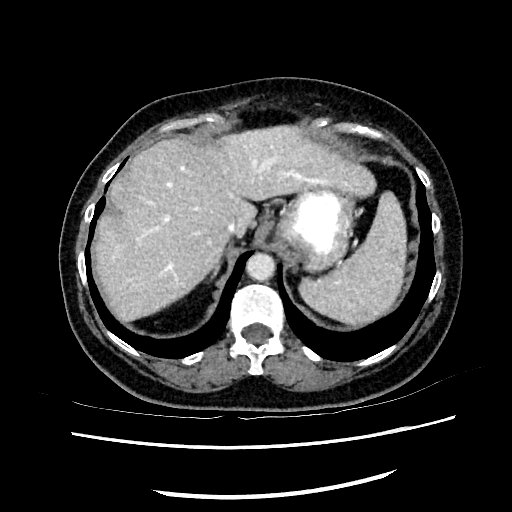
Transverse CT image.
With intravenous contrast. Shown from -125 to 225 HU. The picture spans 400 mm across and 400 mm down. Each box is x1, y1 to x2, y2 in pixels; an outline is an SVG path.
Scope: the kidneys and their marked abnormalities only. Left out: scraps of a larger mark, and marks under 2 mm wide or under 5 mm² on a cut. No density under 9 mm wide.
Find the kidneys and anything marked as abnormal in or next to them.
No kidney is on this slice, which lies less than 3 cm above the level of the kidneys.